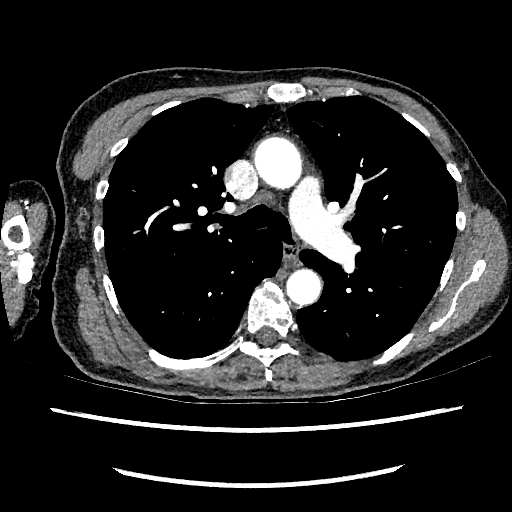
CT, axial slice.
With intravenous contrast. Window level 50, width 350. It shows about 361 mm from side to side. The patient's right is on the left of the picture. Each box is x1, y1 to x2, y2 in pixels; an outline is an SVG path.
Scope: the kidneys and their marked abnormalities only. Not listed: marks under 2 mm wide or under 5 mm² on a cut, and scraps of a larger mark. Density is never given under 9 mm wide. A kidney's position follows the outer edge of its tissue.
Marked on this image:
This slice is about 12 cm above the level of the kidneys and shows no kidney.